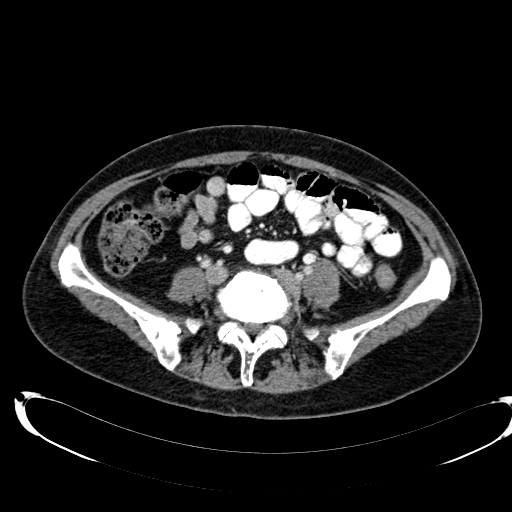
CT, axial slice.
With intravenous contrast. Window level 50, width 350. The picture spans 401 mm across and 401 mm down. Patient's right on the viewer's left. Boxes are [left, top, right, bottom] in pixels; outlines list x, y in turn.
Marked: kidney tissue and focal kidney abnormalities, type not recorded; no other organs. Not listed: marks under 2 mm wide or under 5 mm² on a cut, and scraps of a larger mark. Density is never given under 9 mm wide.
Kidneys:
This slice is less than 3 cm below the level of the kidneys and shows no kidney.